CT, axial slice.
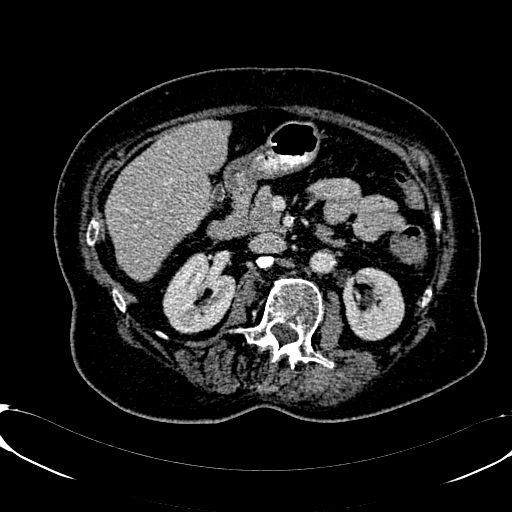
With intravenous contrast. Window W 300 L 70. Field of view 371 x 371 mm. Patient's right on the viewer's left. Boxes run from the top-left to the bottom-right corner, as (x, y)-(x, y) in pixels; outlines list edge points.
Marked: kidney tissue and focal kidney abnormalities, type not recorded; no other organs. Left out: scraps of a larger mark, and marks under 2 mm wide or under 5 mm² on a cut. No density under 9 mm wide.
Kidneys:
Right kidney tissue: outline (198, 253) (203, 253) (206, 255) (210, 264) (210, 274) (200, 287) (198, 299) (194, 303) (194, 304) (199, 307) (201, 304) (210, 298) (213, 294) (211, 286) (215, 279) (219, 276) (232, 277) (235, 280) (235, 292) (228, 310) (218, 324) (208, 330) (195, 334) (186, 334) (177, 331) (169, 324) (163, 311) (162, 302) (167, 287) (176, 272) (190, 257). Left kidney tissue: outline (367, 267) (382, 270) (390, 275) (398, 284) (405, 303) (405, 313) (400, 325) (383, 339) (375, 341) (364, 341) (354, 334) (346, 318) (346, 308) (343, 300) (343, 290) (345, 283) (351, 281) (354, 286) (353, 290) (355, 301) (357, 307) (361, 311) (366, 310) (375, 303) (373, 283) (370, 281) (362, 281) (361, 277) (360, 281) (356, 277) (359, 270).
No lesion is recorded in either kidney on this cut.